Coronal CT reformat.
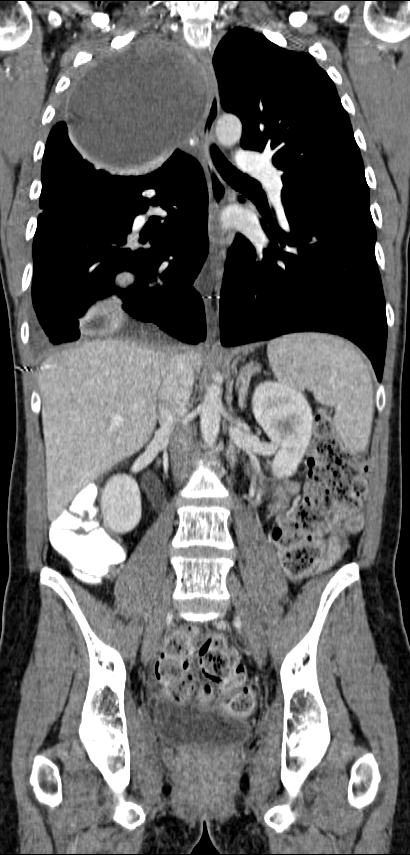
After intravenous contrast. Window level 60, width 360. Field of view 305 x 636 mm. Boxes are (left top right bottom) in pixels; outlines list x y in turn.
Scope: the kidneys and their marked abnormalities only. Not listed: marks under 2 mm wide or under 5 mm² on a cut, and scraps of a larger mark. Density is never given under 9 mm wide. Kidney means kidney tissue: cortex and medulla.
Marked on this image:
The right renal parenchyma is at (100 474 143 534). Left kidney (251 381 313 480).
No focal abnormality is marked in the right kidney on this image.